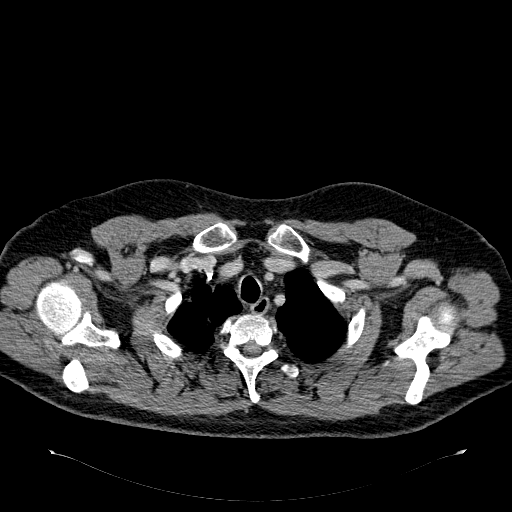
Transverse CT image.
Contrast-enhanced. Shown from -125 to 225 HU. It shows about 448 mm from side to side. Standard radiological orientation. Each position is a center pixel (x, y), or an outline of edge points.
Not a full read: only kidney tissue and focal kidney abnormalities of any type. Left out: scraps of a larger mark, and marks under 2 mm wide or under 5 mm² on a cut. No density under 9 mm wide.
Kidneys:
This slice is roughly 27 cm above the level of the kidneys and shows no kidney.